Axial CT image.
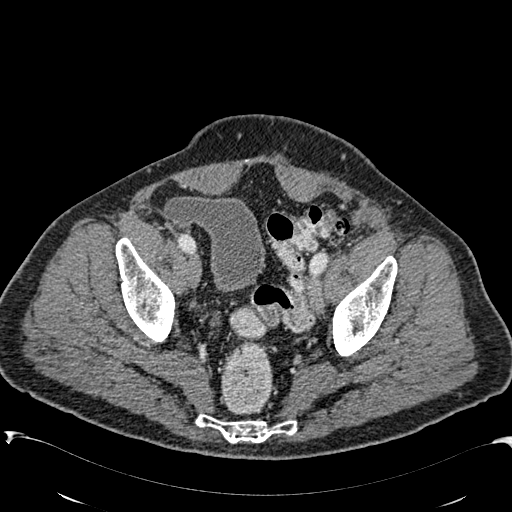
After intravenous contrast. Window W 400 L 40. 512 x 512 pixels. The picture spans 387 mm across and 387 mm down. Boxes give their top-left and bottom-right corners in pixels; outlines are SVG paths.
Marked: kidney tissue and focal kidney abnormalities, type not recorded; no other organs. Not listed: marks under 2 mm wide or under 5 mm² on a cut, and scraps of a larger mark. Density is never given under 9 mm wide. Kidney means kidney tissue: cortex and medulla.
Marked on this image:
The slice lies below the level of the kidneys, by about 14 cm; no kidney tissue is cut.